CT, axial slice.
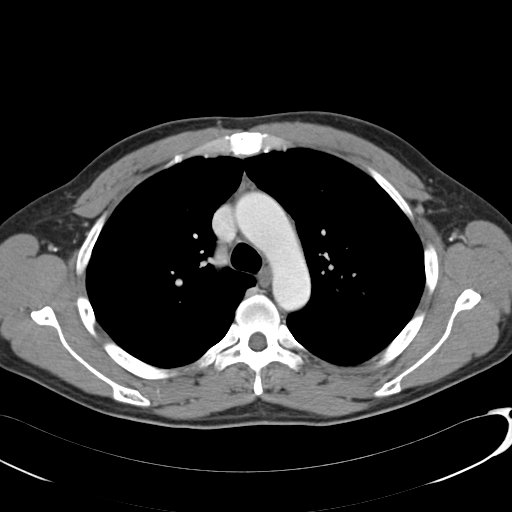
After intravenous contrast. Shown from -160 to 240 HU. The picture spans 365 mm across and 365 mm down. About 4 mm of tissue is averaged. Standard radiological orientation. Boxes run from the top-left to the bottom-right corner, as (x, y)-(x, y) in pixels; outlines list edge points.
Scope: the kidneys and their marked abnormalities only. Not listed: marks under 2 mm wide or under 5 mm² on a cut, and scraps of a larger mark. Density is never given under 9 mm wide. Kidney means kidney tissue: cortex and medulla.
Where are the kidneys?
This slice is about 20 cm above the level of the kidneys and shows no kidney.
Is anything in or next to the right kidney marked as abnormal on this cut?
No.
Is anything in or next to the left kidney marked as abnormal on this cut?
No.